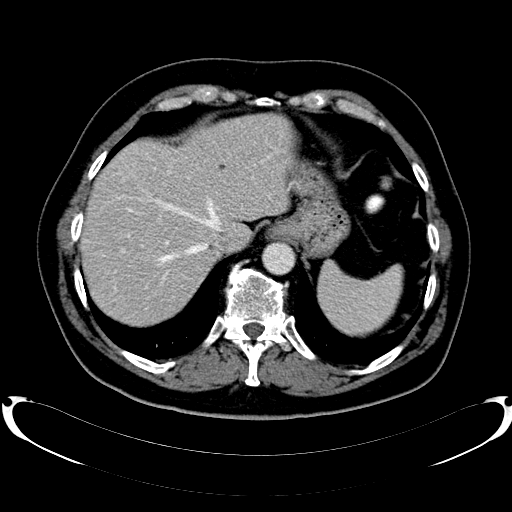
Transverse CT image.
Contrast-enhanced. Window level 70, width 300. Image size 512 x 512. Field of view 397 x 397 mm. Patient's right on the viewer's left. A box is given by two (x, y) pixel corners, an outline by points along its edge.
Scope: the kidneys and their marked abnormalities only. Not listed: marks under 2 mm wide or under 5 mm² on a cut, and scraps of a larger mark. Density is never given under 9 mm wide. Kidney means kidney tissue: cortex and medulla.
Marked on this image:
The slice lies above the level of the kidneys, by about 6 cm; no kidney tissue is cut.